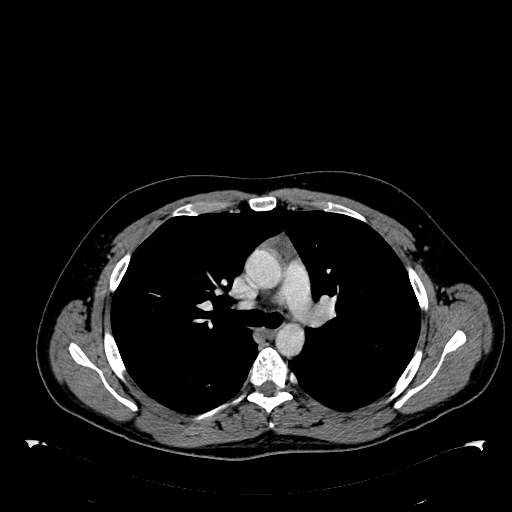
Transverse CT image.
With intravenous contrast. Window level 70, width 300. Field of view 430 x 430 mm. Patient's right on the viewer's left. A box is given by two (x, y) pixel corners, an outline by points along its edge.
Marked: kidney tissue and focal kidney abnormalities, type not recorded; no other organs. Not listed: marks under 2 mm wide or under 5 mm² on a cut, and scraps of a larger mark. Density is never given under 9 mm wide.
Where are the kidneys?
No kidney is on this slice, which lies roughly 18 cm above the level of the kidneys.
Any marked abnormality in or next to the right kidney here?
No.
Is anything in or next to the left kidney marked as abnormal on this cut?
No.